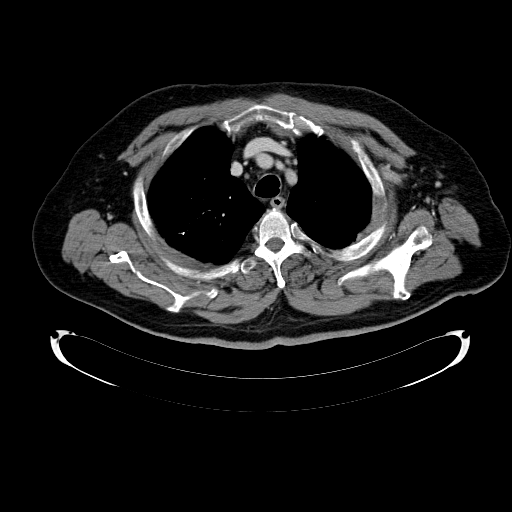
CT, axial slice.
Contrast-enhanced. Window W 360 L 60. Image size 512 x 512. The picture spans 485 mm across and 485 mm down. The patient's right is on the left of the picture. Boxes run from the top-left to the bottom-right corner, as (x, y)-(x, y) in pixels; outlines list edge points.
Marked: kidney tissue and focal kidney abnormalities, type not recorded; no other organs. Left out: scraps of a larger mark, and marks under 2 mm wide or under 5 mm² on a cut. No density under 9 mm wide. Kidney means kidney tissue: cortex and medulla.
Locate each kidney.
This slice is roughly 22 cm above the level of the kidneys and shows no kidney.
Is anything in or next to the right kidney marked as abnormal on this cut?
No.
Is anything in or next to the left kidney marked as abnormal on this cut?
No.